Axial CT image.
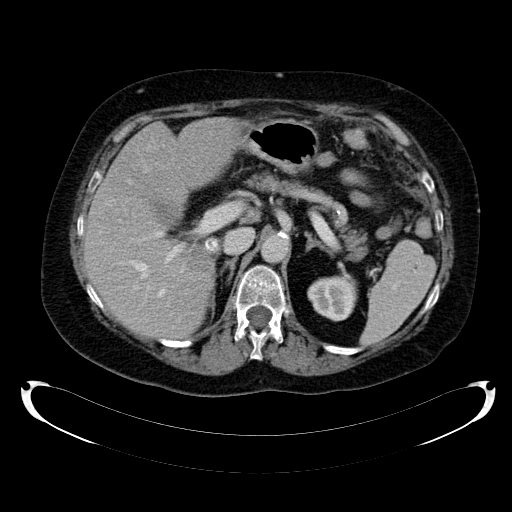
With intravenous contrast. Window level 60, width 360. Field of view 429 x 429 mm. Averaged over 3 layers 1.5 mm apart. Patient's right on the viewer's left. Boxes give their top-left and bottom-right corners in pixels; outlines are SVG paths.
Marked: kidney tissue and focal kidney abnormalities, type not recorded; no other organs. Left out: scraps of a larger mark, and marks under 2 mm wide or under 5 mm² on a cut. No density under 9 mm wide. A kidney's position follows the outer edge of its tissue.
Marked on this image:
No right kidney on this image. Left kidney x1=306 y1=272 x2=359 y2=323, at the level of its upper pole.
No focal abnormality is marked in the left kidney on this image.